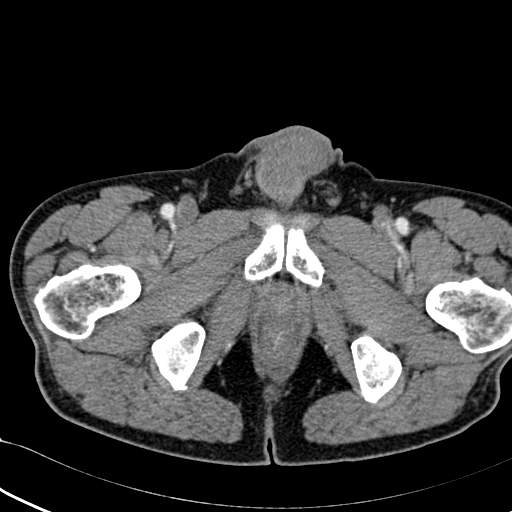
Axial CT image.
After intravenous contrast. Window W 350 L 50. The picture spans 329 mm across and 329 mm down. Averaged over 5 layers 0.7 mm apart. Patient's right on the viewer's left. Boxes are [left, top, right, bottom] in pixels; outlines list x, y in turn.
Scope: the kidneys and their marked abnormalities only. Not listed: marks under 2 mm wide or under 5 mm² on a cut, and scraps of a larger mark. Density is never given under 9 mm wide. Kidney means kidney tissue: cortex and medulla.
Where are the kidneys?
This slice is about 21 cm below the level of the kidney and shows no kidney.
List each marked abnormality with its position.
None.